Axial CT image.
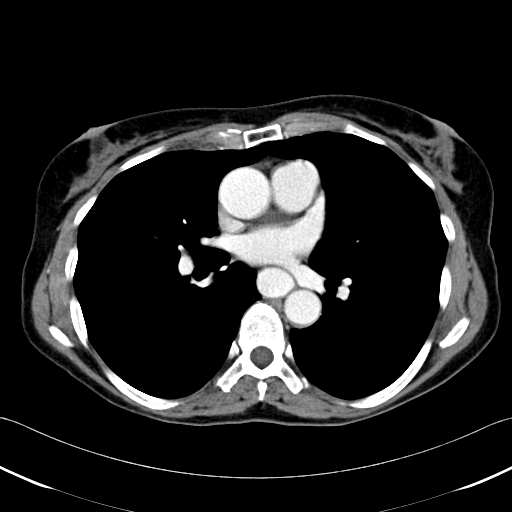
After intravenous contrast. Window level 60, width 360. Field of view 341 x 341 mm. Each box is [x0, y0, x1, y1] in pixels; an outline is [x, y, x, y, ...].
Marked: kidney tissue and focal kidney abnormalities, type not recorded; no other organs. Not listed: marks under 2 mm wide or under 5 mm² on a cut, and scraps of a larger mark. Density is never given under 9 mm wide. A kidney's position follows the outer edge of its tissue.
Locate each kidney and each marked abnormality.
No kidney is on this slice, which lies about 9 cm above the level of the kidneys.